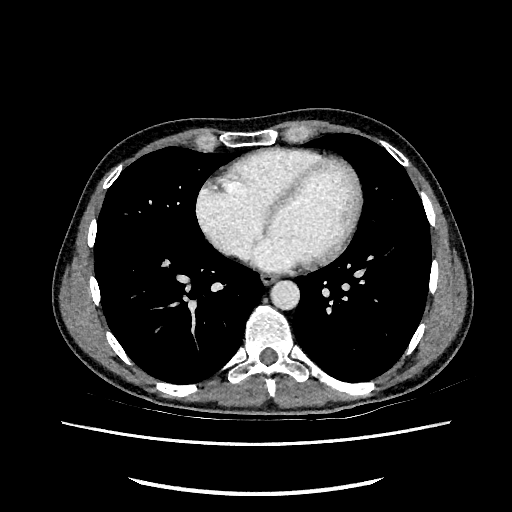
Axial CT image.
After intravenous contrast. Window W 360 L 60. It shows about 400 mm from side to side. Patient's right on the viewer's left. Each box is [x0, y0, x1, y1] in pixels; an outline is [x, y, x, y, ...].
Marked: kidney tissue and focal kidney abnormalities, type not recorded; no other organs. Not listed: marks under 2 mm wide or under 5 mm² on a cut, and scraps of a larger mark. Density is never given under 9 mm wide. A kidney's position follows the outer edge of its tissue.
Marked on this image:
No kidney is on this slice, which lies about 10 cm above the level of the kidneys.